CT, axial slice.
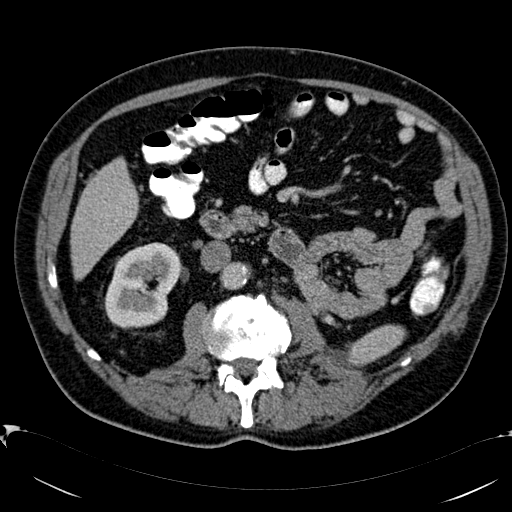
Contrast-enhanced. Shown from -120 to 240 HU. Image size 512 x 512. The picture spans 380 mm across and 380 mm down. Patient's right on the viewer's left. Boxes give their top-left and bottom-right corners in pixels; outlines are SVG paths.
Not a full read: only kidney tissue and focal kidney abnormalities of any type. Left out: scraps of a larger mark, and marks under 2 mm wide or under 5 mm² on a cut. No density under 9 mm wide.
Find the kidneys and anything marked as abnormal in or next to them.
The right renal parenchyma is at x1=103 y1=241 x2=183 y2=329. There is no left kidney.
No focal lesion is recorded in the right kidney on this cut.